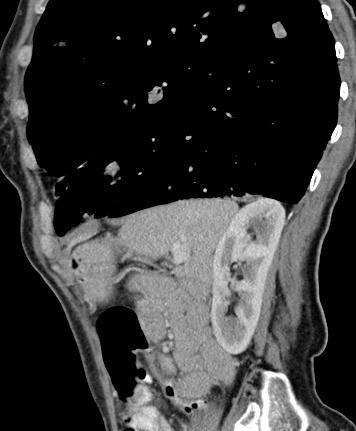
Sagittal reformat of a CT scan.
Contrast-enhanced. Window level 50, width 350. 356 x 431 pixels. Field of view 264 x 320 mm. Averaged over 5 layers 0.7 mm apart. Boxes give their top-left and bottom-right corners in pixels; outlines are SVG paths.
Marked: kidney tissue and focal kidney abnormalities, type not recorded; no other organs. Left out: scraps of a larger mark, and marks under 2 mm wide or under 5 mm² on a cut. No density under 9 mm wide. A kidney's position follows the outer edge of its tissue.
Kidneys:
The left renal parenchyma is at x1=210 y1=196 x2=288 y2=357.
The left kidney shows no marked lesion here.